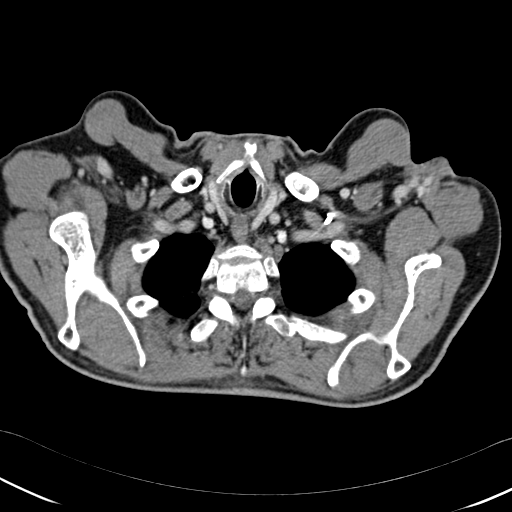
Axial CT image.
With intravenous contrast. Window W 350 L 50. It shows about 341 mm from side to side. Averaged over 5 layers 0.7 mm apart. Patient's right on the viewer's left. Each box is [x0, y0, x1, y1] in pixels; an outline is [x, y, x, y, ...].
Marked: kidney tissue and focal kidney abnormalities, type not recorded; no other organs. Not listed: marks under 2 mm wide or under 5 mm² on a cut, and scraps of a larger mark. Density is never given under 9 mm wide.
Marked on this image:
No kidney is on this slice, which lies roughly 24 cm above the level of the kidneys.